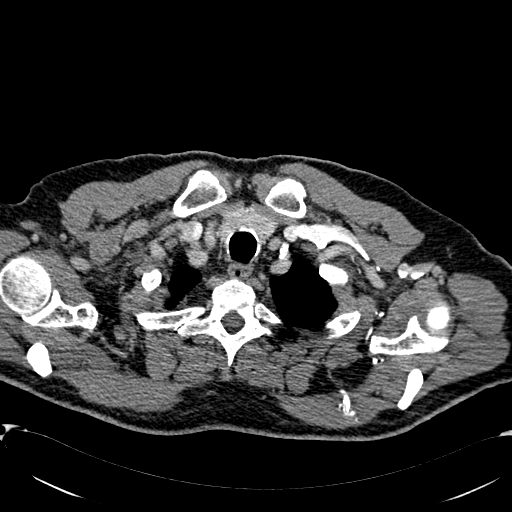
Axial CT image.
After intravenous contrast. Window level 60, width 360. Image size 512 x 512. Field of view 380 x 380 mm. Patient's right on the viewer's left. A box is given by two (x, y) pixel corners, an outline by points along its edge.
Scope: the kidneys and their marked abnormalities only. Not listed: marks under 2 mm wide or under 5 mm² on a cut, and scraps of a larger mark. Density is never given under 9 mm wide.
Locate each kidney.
The slice lies above the level of the kidney, by roughly 27 cm; no kidney tissue is cut.
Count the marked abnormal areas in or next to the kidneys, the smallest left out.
None.